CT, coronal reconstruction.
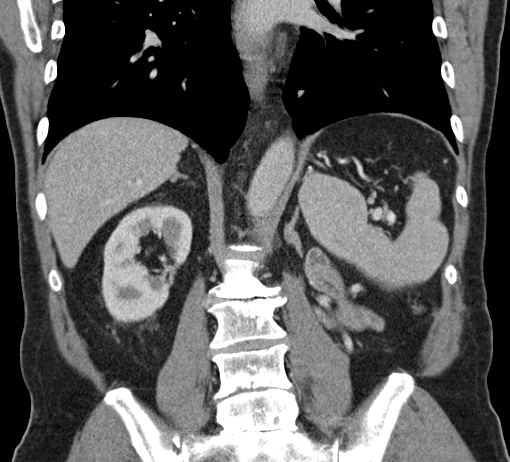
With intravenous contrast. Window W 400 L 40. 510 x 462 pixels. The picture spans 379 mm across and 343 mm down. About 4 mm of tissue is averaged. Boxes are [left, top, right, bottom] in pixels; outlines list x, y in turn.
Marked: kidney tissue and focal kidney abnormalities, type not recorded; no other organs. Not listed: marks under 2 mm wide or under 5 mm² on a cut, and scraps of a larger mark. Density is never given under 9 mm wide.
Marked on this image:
The right renal parenchyma is at [101, 205, 194, 323]. There is no left kidney.
No lesion is recorded in the right kidney on this cut.